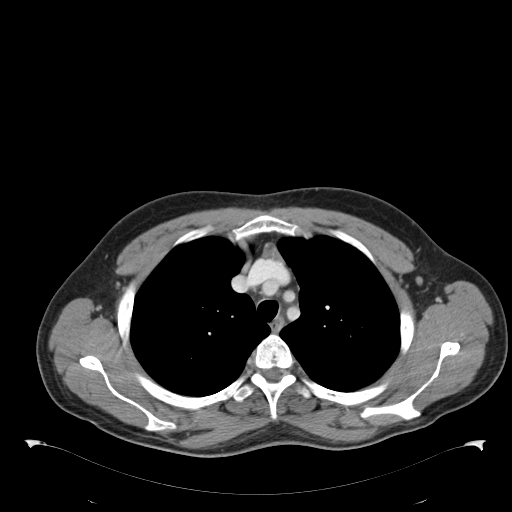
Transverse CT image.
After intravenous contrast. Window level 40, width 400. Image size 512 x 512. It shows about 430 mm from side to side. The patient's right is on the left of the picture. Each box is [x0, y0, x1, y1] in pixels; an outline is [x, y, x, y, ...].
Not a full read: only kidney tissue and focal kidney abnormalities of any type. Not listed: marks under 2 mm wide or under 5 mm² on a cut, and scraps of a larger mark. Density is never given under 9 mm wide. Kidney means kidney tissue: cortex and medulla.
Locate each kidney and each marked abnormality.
This slice is roughly 21 cm above the level of the kidneys and shows no kidney.